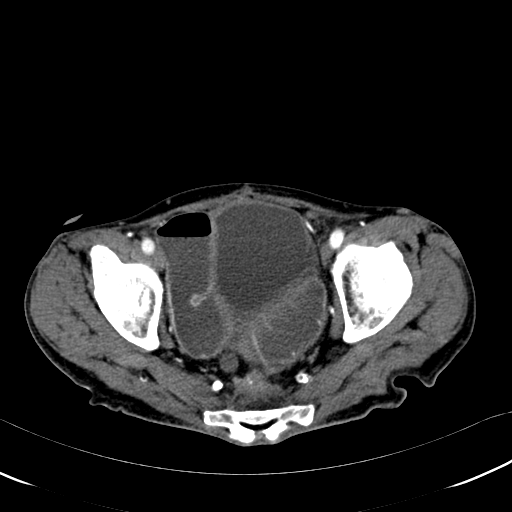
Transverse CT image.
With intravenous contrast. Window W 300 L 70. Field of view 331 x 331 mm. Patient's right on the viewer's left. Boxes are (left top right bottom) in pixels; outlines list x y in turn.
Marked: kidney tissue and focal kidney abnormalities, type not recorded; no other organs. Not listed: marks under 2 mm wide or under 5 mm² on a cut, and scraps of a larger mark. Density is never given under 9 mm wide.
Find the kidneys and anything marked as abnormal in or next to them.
This slice is about 16 cm below the level of the kidneys and shows no kidney.